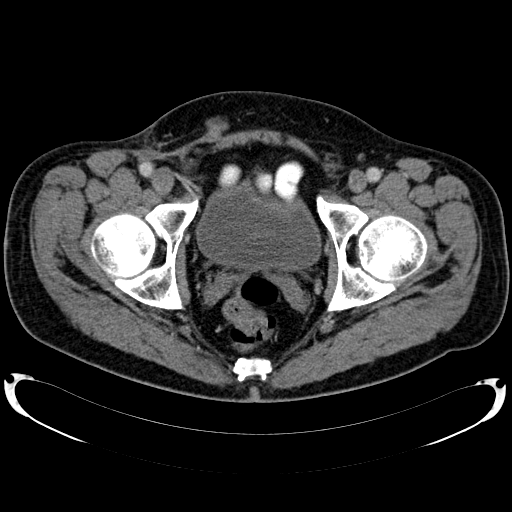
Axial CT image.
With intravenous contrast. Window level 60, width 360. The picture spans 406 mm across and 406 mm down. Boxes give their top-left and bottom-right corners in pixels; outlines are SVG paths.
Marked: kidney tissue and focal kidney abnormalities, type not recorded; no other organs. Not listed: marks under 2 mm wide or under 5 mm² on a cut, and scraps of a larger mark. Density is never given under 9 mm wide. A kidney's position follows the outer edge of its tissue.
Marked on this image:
No kidney is on this slice, which lies about 17 cm below the level of the kidneys.